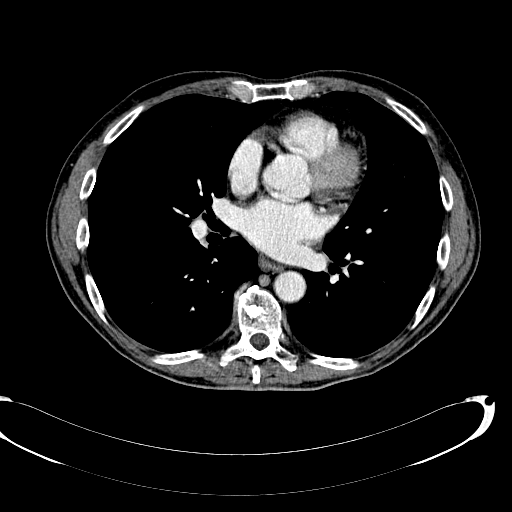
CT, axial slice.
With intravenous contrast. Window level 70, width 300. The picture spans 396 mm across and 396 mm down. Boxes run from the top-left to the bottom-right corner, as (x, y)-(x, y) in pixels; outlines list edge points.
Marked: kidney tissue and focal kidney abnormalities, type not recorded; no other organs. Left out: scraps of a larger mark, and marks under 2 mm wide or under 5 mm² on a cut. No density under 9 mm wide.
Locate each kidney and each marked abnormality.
No kidney is on this slice, which lies roughly 10 cm above the level of the kidney.